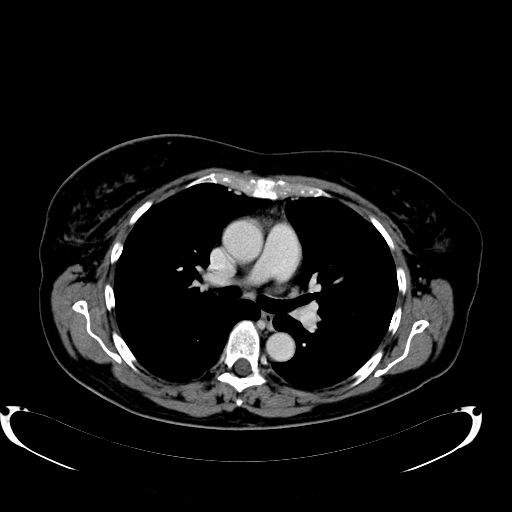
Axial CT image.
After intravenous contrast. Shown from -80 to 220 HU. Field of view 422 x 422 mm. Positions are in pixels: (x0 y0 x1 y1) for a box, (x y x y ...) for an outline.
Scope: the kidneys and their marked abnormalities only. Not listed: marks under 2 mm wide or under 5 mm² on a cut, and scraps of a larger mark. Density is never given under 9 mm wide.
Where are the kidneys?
This slice is roughly 14 cm above the level of the kidneys and shows no kidney.
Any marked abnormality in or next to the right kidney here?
No.
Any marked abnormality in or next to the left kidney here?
No.